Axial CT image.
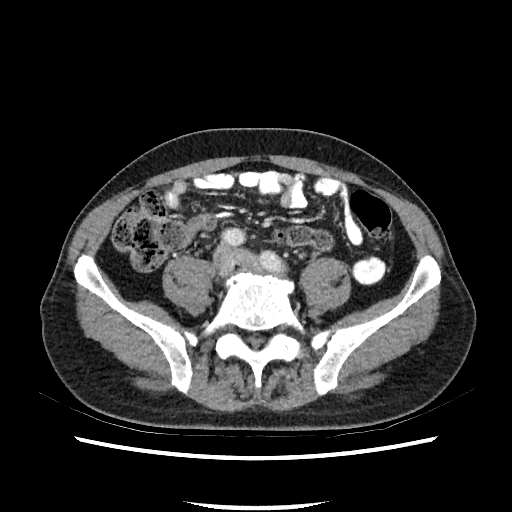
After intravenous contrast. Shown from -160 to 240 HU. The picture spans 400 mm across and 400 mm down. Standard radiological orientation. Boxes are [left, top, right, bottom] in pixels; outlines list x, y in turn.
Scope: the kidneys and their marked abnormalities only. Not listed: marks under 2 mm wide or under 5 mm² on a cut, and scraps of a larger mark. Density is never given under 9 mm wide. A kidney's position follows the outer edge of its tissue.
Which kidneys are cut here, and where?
The slice lies below the level of the kidneys, by roughly 7 cm; no kidney tissue is cut.
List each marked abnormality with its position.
None.